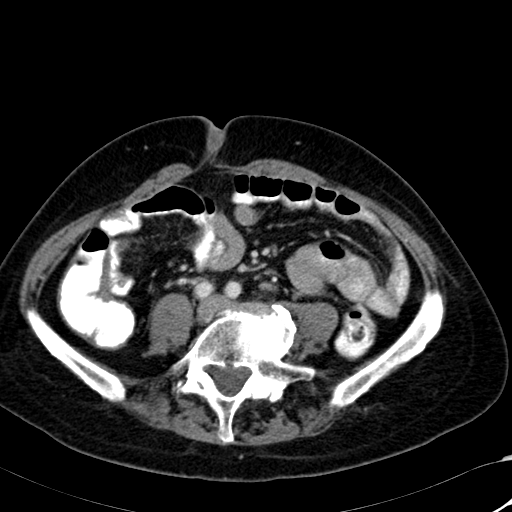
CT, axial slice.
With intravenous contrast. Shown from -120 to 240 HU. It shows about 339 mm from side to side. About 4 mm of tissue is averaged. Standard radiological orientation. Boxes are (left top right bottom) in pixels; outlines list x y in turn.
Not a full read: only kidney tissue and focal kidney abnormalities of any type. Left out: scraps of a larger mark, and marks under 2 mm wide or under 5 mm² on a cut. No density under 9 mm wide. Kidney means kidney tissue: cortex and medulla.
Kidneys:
This slice is about 4 cm below the level of the kidney and shows no kidney.